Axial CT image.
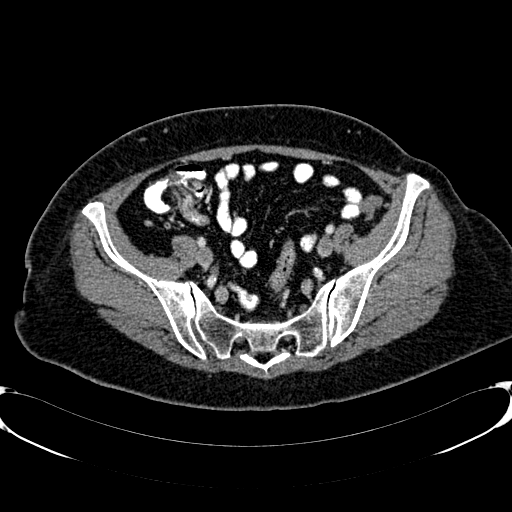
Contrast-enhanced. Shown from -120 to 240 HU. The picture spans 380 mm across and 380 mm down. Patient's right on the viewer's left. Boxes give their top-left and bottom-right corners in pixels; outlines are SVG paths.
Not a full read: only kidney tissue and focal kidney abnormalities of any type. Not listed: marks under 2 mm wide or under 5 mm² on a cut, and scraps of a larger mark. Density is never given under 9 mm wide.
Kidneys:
The slice lies below the level of the kidney, by about 7 cm; no kidney tissue is cut.